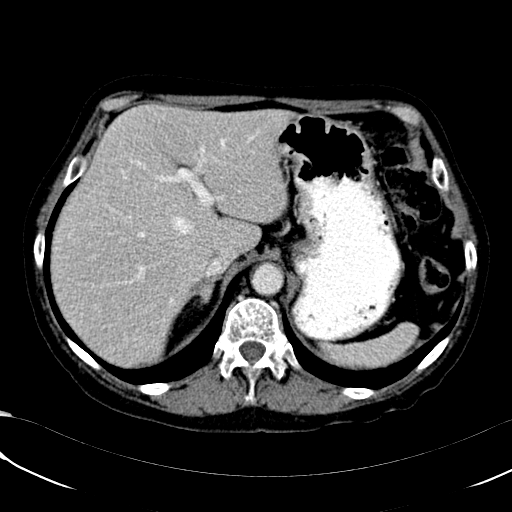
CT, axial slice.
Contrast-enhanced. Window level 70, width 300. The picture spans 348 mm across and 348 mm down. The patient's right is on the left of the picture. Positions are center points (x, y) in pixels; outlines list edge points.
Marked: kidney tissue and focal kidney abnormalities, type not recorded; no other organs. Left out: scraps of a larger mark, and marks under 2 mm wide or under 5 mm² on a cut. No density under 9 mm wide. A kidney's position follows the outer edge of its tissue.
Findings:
No kidney is on this slice, which lies less than 3 cm above the level of the kidneys.